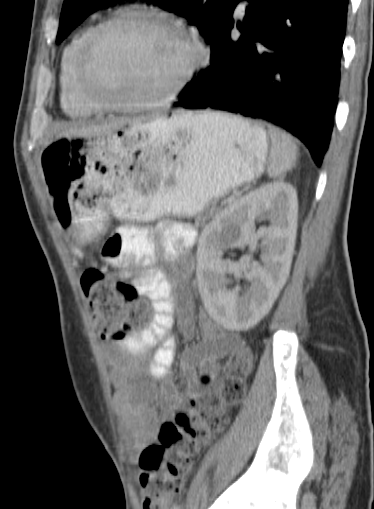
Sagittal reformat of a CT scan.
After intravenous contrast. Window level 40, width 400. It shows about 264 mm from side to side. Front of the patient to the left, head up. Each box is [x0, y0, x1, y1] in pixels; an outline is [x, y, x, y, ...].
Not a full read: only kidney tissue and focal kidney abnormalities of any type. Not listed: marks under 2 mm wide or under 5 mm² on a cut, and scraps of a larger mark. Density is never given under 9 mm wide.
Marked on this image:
Left kidney [195, 179, 300, 333].
The left kidney has a focal abnormality of 14 x 14 mm, anterior interpolar region, at [222, 222, 243, 241]; mean about 40 HU, darker than the nearby kidney tissue (about 80 HU).